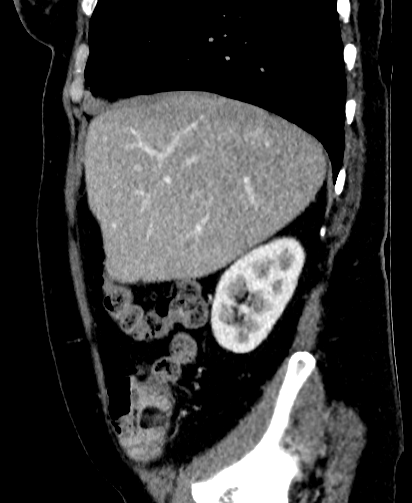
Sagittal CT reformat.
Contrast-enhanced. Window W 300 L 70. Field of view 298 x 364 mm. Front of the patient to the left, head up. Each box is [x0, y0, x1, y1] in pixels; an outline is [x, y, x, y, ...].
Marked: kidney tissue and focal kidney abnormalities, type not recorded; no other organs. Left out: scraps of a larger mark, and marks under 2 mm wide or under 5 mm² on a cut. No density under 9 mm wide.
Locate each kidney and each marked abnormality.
Right kidney tissue: [210, 236, 307, 355].
No focal abnormality is marked in the right kidney on this image.